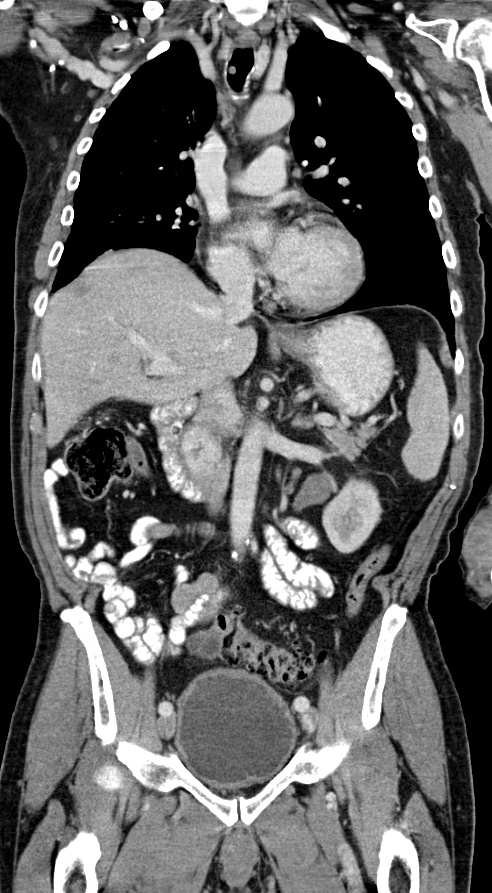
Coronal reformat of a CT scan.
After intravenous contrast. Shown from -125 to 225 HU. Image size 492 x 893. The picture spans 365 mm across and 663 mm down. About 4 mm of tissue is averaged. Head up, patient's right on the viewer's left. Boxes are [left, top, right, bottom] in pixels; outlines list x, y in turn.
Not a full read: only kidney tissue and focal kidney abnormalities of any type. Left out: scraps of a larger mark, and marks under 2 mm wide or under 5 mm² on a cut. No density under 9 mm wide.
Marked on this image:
Right kidney tissue: outline [193, 427, 202, 427, 206, 429, 220, 443, 220, 457, 214, 467, 208, 472, 197, 472, 193, 470, 183, 457, 182, 442]; the outlined structure lies near the midline and may not be kidney. Left kidney tissue: outline [352, 478, 364, 479, 372, 484, 378, 493, 380, 504, 382, 507, 382, 513, 378, 523, 364, 544, 351, 554, 342, 554, 338, 552, 330, 543, 326, 535, 323, 524, 323, 514, 329, 503, 338, 495, 346, 483].
No focal abnormality is marked in either kidney on this image.